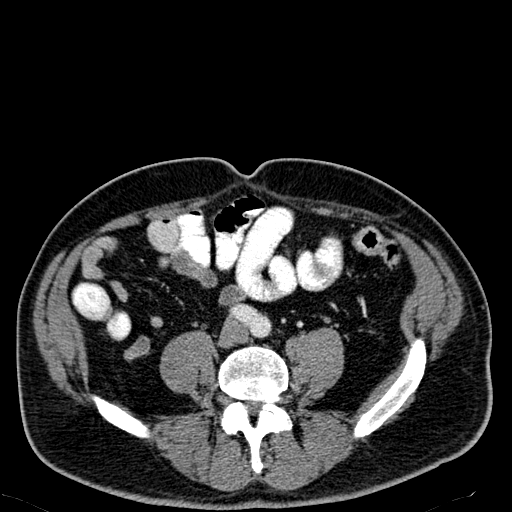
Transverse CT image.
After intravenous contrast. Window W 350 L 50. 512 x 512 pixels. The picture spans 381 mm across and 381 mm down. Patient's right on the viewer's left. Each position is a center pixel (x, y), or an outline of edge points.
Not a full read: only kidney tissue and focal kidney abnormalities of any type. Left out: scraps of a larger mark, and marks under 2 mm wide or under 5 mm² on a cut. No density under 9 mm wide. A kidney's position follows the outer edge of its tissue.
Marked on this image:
The slice lies below the level of the kidneys, by about 5 cm; no kidney tissue is cut.